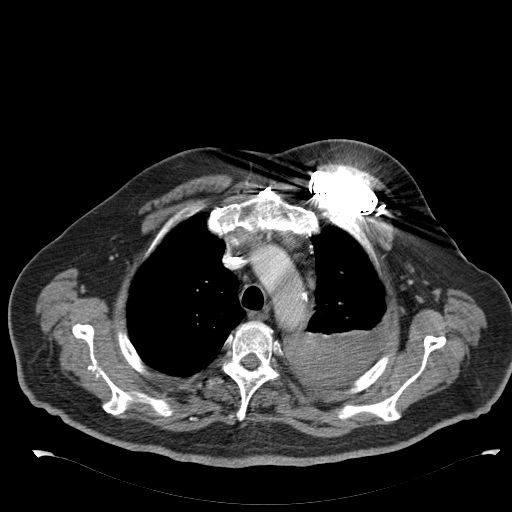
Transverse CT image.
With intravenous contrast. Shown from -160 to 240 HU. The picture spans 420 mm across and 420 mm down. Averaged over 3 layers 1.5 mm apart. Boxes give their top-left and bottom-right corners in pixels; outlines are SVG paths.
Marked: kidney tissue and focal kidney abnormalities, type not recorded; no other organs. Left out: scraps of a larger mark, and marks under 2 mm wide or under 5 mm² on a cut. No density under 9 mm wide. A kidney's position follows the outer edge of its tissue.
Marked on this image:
This slice is roughly 21 cm above the level of the kidneys and shows no kidney.